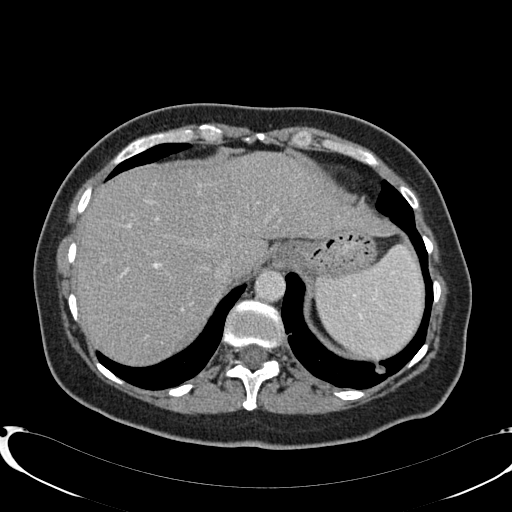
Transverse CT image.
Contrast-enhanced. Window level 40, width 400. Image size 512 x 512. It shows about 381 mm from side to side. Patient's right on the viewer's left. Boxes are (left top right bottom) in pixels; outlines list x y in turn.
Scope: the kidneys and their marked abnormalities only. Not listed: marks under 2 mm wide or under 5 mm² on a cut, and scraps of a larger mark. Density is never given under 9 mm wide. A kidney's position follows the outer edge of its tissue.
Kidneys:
No kidney is on this slice, which lies roughly 3 cm above the level of the kidneys.